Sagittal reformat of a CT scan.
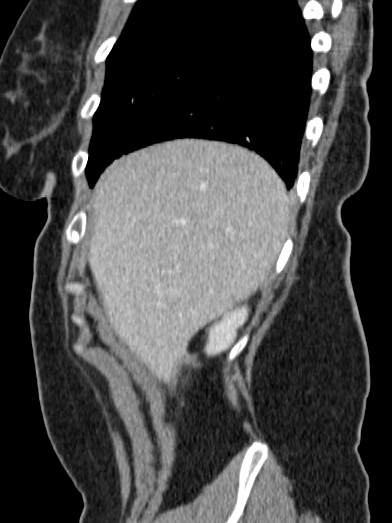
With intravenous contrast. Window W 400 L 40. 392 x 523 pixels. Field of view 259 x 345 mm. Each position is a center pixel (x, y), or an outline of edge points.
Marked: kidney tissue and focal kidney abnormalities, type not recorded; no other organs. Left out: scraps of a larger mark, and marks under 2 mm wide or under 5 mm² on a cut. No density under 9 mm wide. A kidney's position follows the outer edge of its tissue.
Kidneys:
Right kidney tissue: outline (235, 307) (246, 308) (247, 318) (245, 323) (235, 331) (236, 336) (232, 342) (232, 345) (224, 352) (220, 354) (208, 354) (204, 351) (204, 342) (207, 339) (208, 333) (213, 328) (214, 323) (220, 320) (225, 314) (230, 313).
No focal abnormality is marked in the right kidney on this image.